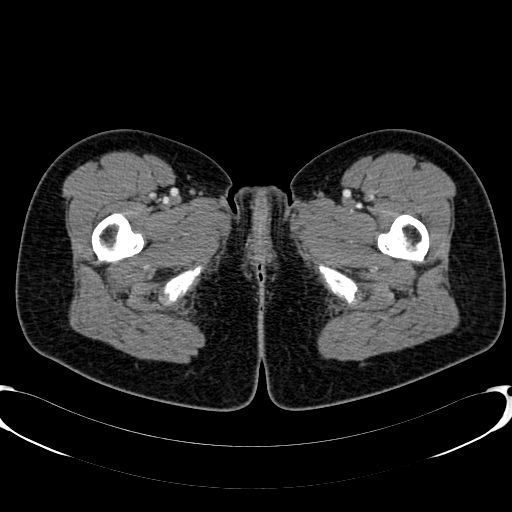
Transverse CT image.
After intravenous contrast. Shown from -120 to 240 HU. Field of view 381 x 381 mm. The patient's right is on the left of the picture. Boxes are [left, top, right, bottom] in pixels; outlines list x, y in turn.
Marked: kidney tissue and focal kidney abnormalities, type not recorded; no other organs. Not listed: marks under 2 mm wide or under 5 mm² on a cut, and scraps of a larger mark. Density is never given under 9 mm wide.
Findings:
The slice lies below the level of the kidneys, by about 21 cm; no kidney tissue is cut.